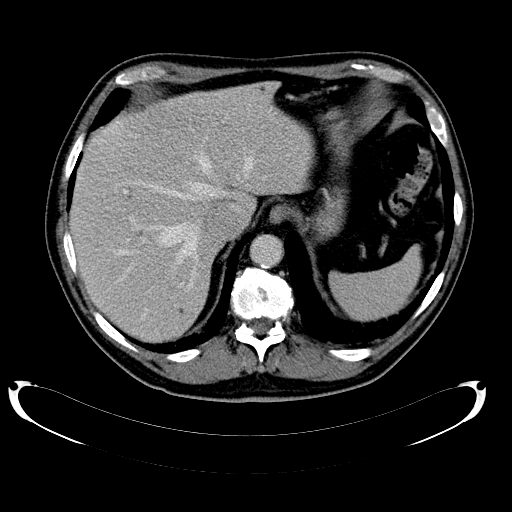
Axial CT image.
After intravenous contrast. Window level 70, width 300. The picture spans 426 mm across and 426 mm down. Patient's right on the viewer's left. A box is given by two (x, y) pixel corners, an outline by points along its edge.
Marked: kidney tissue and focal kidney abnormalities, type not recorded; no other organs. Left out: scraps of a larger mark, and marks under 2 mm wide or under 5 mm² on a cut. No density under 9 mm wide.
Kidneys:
The slice lies above the level of the kidneys, by less than 3 cm; no kidney tissue is cut.